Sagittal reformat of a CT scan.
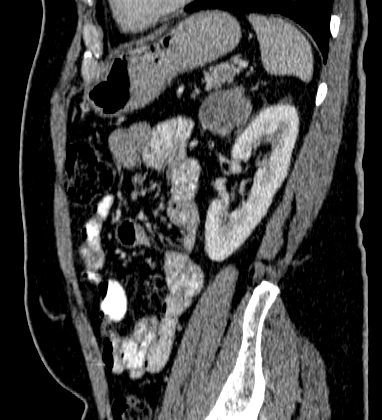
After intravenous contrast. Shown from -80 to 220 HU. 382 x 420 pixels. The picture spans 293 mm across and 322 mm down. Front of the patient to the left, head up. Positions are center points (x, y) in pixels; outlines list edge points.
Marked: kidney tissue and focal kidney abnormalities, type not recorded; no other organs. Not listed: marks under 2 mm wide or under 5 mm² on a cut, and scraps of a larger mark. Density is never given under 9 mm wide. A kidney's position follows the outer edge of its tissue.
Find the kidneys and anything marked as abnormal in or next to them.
Left kidney tissue: outline (282, 102) (293, 104) (298, 110) (299, 115) (298, 134) (296, 136) (294, 149) (291, 154) (289, 170) (283, 179) (282, 184) (274, 195) (268, 208) (268, 211) (250, 234) (250, 236) (243, 242) (243, 244) (235, 252) (233, 252) (224, 260) (211, 260) (208, 256) (205, 242) (205, 223) (208, 216) (210, 202) (217, 197) (222, 202) (224, 206) (224, 211) (227, 215) (238, 209) (242, 203) (247, 200) (252, 189) (253, 180) (256, 175) (257, 167) (261, 162) (263, 162) (268, 157) (268, 154) (272, 148) (269, 143) (260, 143) (252, 153) (251, 158) (244, 162) (236, 162) (233, 158) (233, 147) (236, 142) (236, 139) (243, 132) (244, 129) (252, 122) (252, 120) (255, 119) (262, 111) (268, 107) (271, 107).
The left kidney shows no marked focal lesion here.